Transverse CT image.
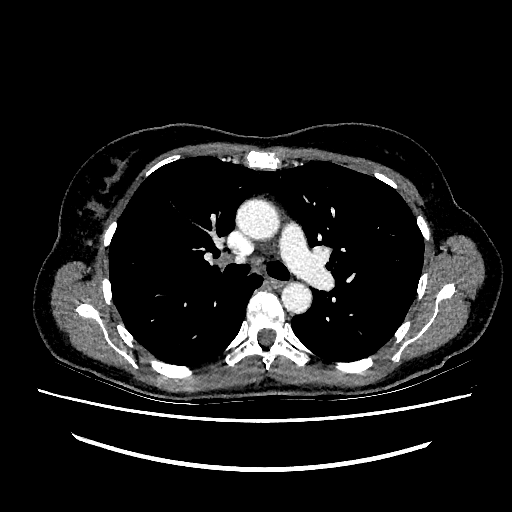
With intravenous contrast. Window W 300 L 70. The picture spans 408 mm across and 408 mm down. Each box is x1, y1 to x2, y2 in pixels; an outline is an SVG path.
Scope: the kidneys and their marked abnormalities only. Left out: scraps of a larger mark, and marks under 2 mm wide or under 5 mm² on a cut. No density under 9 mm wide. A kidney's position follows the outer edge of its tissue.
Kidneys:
No kidney is on this slice, which lies about 16 cm above the level of the kidneys.